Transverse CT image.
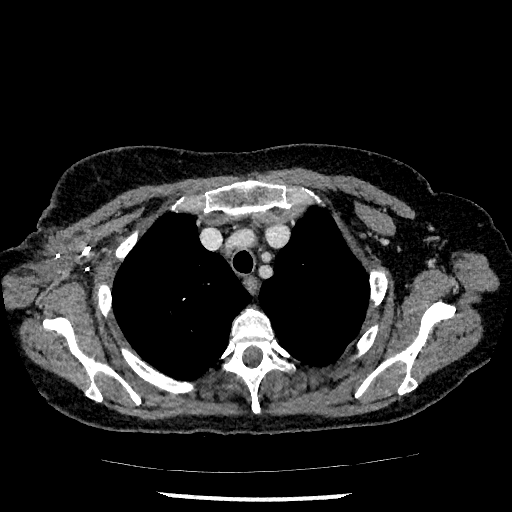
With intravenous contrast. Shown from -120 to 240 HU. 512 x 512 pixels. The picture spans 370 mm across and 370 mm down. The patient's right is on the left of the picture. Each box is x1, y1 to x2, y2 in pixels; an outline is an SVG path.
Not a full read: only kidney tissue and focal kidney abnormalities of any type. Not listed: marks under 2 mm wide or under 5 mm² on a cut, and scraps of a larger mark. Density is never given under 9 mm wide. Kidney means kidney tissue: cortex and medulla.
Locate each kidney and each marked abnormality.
This slice is about 24 cm above the level of the kidneys and shows no kidney.